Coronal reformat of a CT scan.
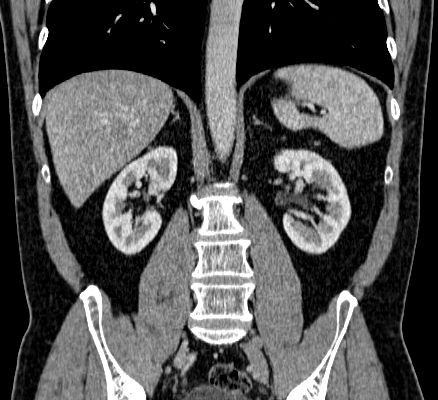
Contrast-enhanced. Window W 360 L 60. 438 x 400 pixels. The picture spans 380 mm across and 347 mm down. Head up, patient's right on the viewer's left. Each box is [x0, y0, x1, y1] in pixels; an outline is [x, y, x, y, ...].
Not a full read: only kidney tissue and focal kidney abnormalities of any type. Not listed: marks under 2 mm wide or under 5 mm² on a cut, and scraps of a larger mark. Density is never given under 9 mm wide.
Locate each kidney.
Right kidney tissue: outline [165, 145, 168, 147, 173, 147, 177, 154, 176, 180, 170, 189, 156, 189, 153, 186, 153, 181, 151, 180, 149, 174, 147, 172, 142, 177, 141, 180, 134, 183, 128, 190, 128, 194, 122, 210, 125, 213, 131, 215, 132, 230, 135, 229, 135, 223, 140, 224, 142, 222, 143, 218, 147, 215, 146, 211, 148, 209, 155, 209, 158, 211, 162, 218, 160, 230, 149, 244, 142, 249, 138, 254, 133, 254, 129, 256, 122, 253, 110, 242, 105, 230, 103, 221, 103, 208, 106, 194, 118, 173, 129, 163, 147, 154, 150, 151, 158, 147, 163, 147]. Left kidney tissue: outline [285, 149, 305, 149, 315, 152, 334, 166, 344, 183, 351, 204, 350, 220, 343, 229, 340, 239, 323, 254, 310, 254, 304, 252, 292, 242, 286, 233, 283, 221, 283, 215, 285, 214, 292, 215, 294, 218, 299, 220, 301, 223, 308, 227, 312, 227, 320, 222, 321, 219, 319, 215, 328, 214, 329, 212, 326, 209, 328, 205, 328, 202, 325, 200, 324, 196, 327, 193, 326, 192, 321, 189, 315, 188, 315, 185, 313, 183, 309, 183, 303, 178, 296, 176, 296, 172, 294, 170, 276, 170, 273, 164, 274, 156].
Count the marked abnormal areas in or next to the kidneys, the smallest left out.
None.
No focal abnormality is marked in either kidney on this image.